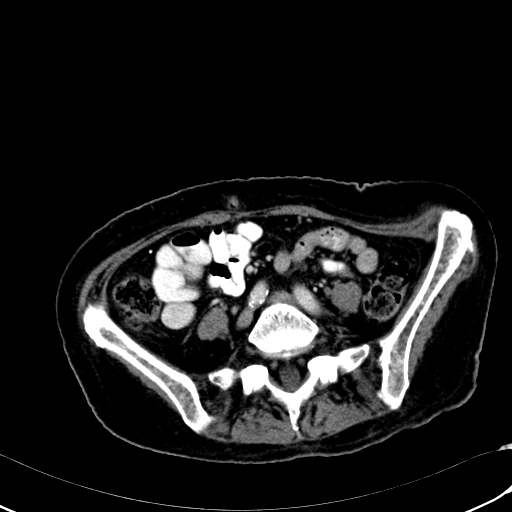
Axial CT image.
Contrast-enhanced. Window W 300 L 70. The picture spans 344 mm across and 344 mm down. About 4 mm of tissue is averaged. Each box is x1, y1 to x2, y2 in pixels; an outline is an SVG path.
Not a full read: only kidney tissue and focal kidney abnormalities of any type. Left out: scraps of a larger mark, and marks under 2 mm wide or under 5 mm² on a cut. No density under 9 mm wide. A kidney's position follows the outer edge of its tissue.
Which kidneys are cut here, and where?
The slice lies below the level of the kidneys, by about 4 cm; no kidney tissue is cut.
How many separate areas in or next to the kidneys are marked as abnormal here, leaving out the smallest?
None.